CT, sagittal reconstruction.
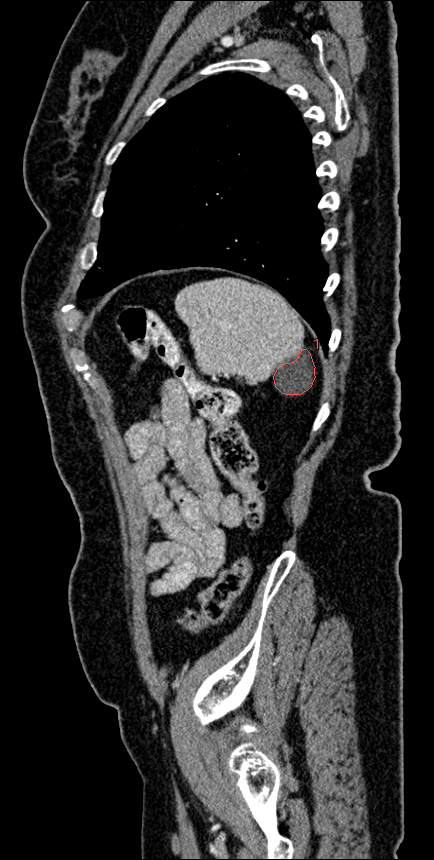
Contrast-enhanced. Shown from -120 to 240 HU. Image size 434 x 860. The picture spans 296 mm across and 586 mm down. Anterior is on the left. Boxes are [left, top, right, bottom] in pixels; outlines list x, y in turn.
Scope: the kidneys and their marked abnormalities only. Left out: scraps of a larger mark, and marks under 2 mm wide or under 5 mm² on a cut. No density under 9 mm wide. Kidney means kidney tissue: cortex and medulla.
On the left, this cut meets only the focal lesion; it joins the kidney tissue on other slices.
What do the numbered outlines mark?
1. The left kidney has a focal lesion of 32 mm, average density 10 HU, close to water in density.